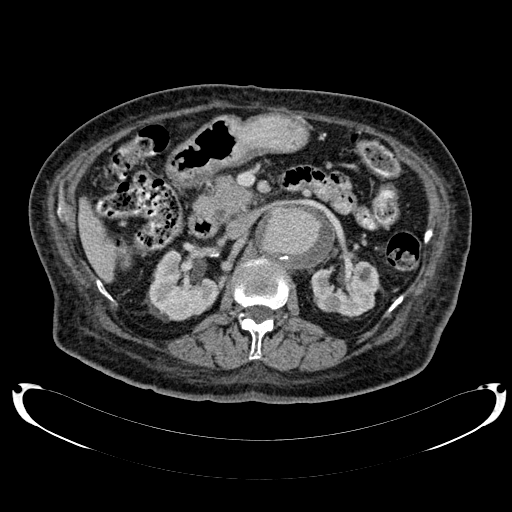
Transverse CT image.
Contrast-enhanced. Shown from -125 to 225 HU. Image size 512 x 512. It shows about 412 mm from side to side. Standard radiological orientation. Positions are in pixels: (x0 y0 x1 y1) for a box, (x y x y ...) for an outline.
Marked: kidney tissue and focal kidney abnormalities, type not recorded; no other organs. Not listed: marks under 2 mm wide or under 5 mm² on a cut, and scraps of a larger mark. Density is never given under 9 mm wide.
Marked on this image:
Right kidney tissue: outline (170 251 178 252 180 255 179 269 181 271 181 276 178 283 176 284 177 285 184 287 195 287 200 285 205 278 209 278 210 280 216 282 220 286 219 295 217 296 213 304 205 312 201 314 196 314 195 316 186 319 182 319 181 321 170 319 164 312 156 307 150 298 149 294 150 286 152 285 154 280 154 273 157 269 158 263 164 255 166 255). Left kidney tissue: outline (362 261 368 262 378 272 379 288 377 292 374 294 374 307 370 311 361 314 357 317 343 316 342 314 337 312 322 311 317 306 316 302 319 299 317 297 314 299 313 296 312 277 314 273 321 270 328 270 332 273 331 278 329 279 329 282 334 287 334 290 341 290 344 293 347 293 348 295 349 292 349 286 352 279 353 268 358 262).
| Finding | Site and notes | Size | Density | Location |
|---|---|---|---|---|
| lesion, right kidney | posterolateral part | 29 x 11 mm | attenuation near 5 HU, darker than the nearby kidney tissue (about 120 HU) | (144 292 171 324) |
| lesion, left kidney | only its edge is cut here | - | - | (315 296 320 302) |
| lesion, left kidney | anterolateral part | 13 x 9 mm | - | (358 266 373 283) |